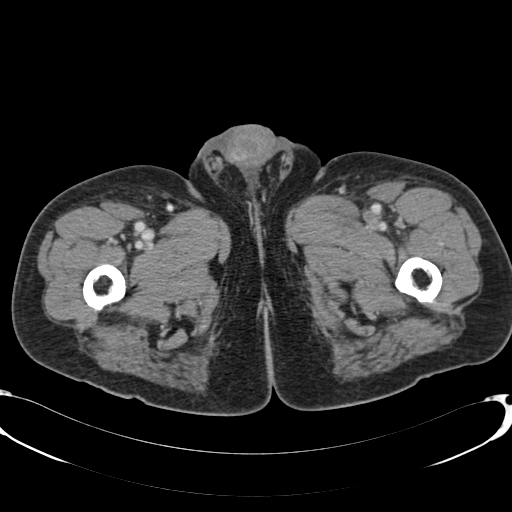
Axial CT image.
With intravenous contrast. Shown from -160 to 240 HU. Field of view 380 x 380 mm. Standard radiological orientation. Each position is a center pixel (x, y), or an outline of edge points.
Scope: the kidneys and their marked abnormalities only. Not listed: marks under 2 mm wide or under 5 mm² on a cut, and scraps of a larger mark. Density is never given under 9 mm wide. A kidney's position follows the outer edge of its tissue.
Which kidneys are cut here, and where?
This slice is about 25 cm below the level of the kidneys and shows no kidney.
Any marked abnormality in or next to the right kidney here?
No.
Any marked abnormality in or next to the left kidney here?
No.